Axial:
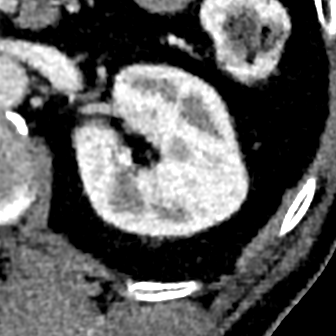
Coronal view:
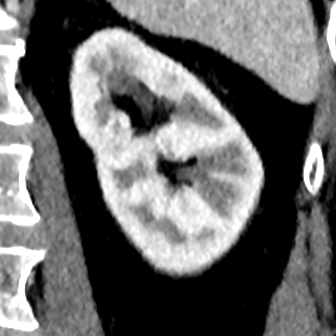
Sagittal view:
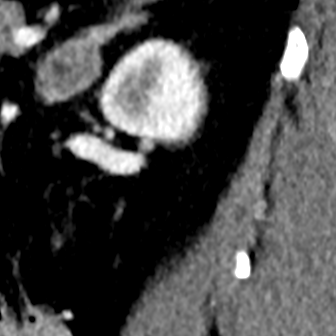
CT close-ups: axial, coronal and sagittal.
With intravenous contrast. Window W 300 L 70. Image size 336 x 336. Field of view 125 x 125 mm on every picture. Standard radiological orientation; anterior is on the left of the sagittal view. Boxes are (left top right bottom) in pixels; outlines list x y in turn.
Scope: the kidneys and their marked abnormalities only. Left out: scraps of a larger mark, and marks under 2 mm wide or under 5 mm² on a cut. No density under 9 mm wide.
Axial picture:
The left renal parenchyma is at (71 63 251 240).
The left kidney shows no marked lesion here.
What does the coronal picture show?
Left kidney tissue: (67 24 266 278).
The left kidney shows no marked lesion here.
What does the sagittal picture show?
Left kidney tissue: (97 36 207 146).
No focal abnormality is marked in the left kidney on this image.